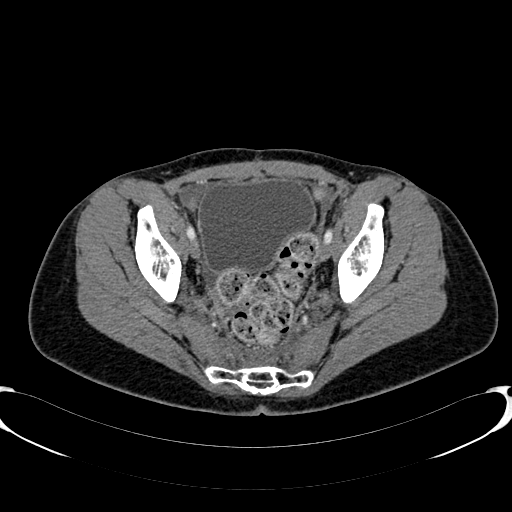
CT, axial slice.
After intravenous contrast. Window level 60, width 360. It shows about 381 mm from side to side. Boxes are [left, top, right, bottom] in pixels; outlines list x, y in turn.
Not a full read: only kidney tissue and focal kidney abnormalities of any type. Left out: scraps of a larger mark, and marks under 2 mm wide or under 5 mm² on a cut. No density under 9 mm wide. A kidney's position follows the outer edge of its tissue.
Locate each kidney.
No kidney is on this slice, which lies roughly 11 cm below the level of the kidneys.
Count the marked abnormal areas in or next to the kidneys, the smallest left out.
None.